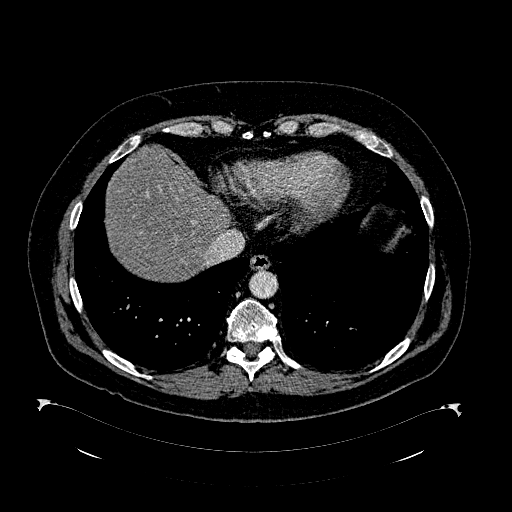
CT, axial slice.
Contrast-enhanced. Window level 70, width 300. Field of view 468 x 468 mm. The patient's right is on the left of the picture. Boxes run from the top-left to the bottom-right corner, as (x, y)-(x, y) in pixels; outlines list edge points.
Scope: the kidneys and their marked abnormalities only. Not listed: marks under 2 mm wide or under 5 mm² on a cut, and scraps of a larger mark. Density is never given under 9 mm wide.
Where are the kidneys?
This slice is about 6 cm above the level of the kidneys and shows no kidney.
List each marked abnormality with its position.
None.